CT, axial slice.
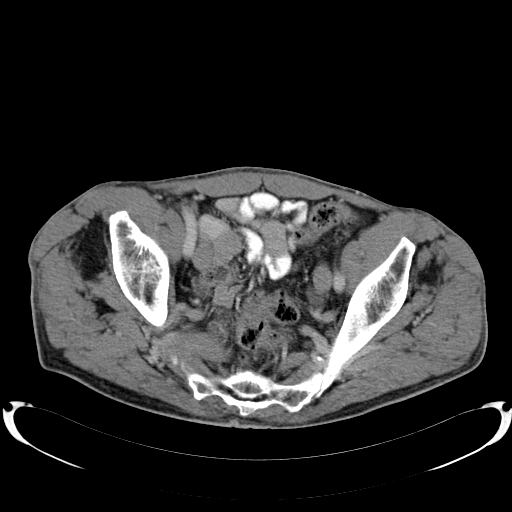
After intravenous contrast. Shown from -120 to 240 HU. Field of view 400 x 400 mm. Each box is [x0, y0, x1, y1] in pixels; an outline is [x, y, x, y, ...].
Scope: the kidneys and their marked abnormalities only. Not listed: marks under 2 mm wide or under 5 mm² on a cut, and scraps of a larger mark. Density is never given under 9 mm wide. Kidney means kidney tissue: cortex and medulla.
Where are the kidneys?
This slice is about 10 cm below the level of the kidneys and shows no kidney.
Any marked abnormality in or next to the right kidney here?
No.
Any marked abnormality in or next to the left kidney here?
No.